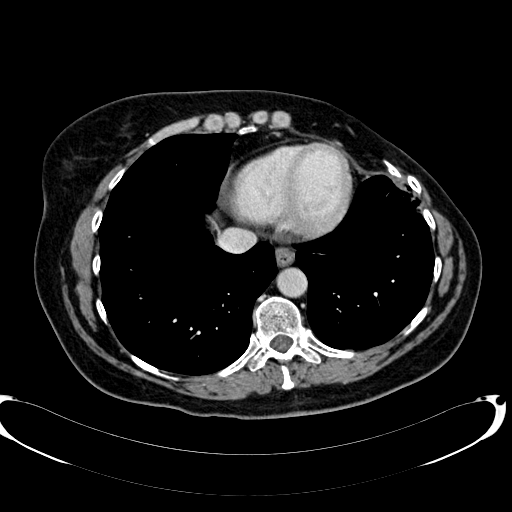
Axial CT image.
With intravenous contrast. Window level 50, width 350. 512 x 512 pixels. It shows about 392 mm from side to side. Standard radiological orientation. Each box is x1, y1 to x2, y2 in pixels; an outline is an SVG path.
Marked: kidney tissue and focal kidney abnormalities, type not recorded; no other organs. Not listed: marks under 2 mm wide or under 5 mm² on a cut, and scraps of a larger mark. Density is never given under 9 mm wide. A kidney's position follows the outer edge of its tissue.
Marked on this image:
No kidney is on this slice, which lies about 6 cm above the level of the kidneys.